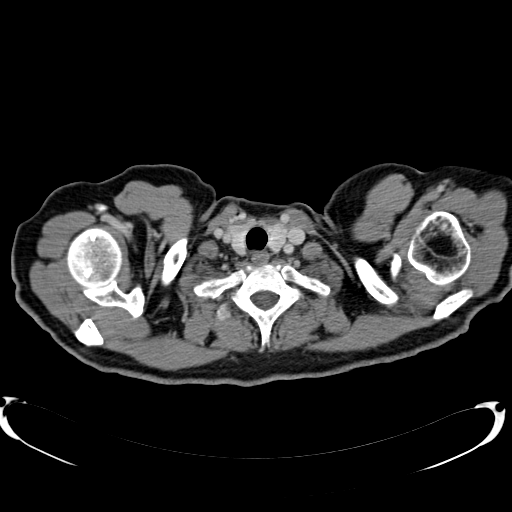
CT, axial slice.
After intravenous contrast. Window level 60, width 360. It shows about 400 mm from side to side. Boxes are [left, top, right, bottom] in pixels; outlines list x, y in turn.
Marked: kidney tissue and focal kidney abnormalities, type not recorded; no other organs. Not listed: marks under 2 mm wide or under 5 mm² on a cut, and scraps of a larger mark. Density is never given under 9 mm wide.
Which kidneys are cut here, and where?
This slice is roughly 24 cm above the level of the kidneys and shows no kidney.
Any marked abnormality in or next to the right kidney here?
No.
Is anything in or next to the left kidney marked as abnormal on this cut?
No.